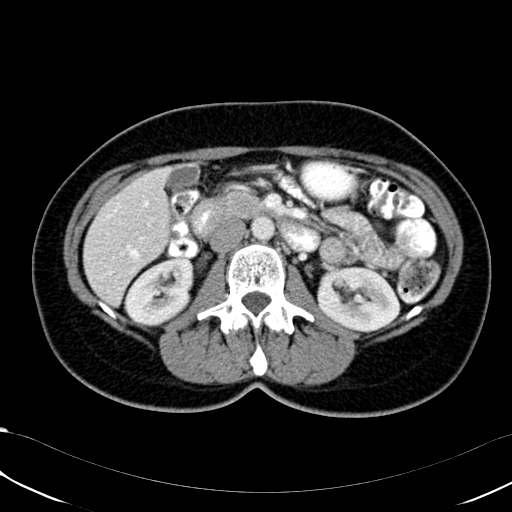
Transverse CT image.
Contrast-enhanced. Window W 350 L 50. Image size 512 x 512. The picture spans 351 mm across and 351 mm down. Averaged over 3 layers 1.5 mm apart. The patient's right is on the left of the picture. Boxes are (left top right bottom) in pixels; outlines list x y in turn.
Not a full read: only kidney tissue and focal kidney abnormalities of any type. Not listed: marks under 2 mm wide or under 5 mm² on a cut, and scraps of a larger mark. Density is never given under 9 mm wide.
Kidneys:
Right kidney tissue: outline (169 260 190 261 191 266 193 267 193 284 191 285 190 290 188 291 187 305 175 317 167 319 165 322 161 322 160 324 144 325 139 324 138 322 134 322 128 315 127 310 125 309 125 300 127 299 131 287 147 270 154 267 155 265 164 263 165 261). Left kidney tissue: outline (340 268 369 268 370 270 376 271 377 273 381 274 384 277 385 281 394 290 398 302 400 303 400 311 398 313 397 318 394 321 392 321 391 324 389 324 387 327 382 328 381 330 370 331 369 333 365 333 364 331 353 330 352 328 346 327 345 325 340 324 339 322 331 318 319 306 319 284 321 283 322 277 325 274 330 273 331 271 339 270).
No focal abnormality is marked in either kidney on this image.